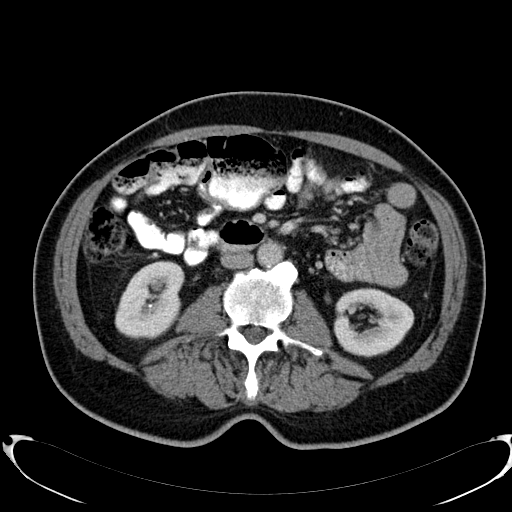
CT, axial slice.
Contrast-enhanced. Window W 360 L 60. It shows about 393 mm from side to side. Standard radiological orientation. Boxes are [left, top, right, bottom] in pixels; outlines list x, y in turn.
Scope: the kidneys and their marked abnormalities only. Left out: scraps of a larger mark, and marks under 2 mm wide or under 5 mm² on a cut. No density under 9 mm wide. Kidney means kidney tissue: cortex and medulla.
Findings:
Right kidney tissue: outline [158, 261, 169, 261, 175, 263, 178, 266, 180, 266, 182, 271, 184, 272, 184, 283, 182, 284, 177, 293, 177, 299, 180, 306, 178, 307, 176, 318, 171, 326, 163, 334, 158, 336, 133, 337, 125, 335, 123, 332, 119, 330, 116, 324, 117, 310, 119, 309, 122, 294, 125, 292, 130, 281, 137, 272, 140, 271, 142, 268, 148, 266, 149, 264]. Left kidney tissue: outline [358, 289, 380, 290, 390, 294, 391, 296, 397, 298, 398, 300, 403, 301, 412, 310, 412, 327, 406, 333, 403, 340, 395, 348, 389, 350, 386, 353, 376, 354, 375, 356, 360, 356, 359, 354, 348, 352, 346, 349, 344, 349, 343, 346, 340, 344, 339, 340, 337, 339, 334, 327, 337, 316, 337, 301, 345, 293, 352, 292].
No focal abnormality is marked in either kidney on this image.